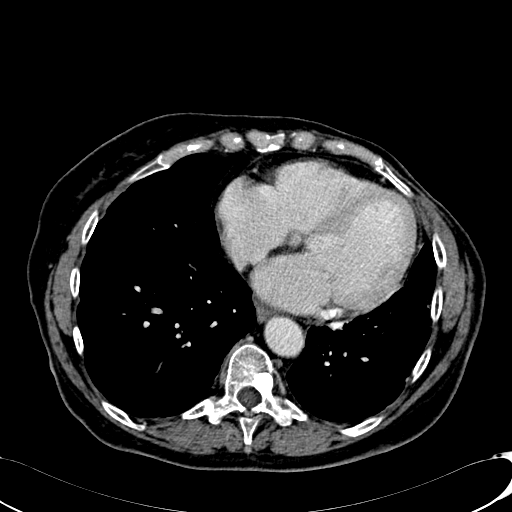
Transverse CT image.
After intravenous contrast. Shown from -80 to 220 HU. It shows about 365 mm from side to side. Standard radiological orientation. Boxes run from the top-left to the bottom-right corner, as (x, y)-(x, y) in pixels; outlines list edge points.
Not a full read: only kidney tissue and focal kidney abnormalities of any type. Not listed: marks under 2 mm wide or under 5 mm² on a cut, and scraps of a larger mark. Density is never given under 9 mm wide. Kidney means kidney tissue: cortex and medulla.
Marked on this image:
No kidney is on this slice, which lies about 6 cm above the level of the kidneys.